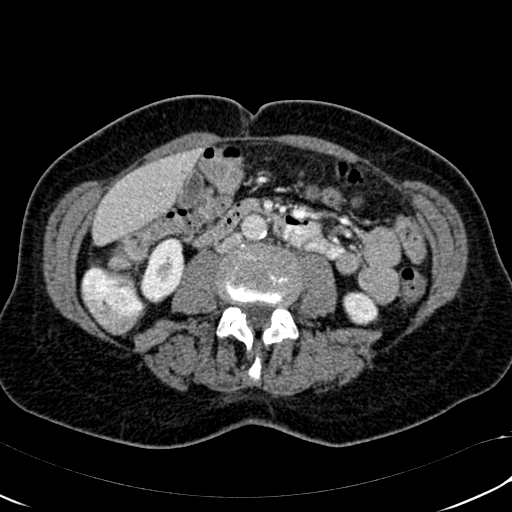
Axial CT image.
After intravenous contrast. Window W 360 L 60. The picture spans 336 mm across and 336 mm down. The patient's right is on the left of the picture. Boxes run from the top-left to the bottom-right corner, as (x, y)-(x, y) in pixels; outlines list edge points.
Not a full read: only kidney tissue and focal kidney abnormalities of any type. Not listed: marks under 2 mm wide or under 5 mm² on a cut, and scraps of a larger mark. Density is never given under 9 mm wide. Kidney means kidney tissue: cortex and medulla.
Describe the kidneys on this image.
Right kidney tissue: outline (167, 239) (175, 239) (181, 243) (184, 259) (184, 271) (177, 290) (165, 297) (159, 303) (156, 303) (144, 297) (141, 291) (141, 286) (149, 258) (155, 248); the slice crosses its lower pole. Left kidney tissue: outline (350, 293) (362, 295) (369, 299) (374, 304) (378, 311) (377, 318) (366, 323) (361, 324) (353, 323) (351, 321) (348, 312) (344, 306) (344, 298), cut through its lower pole.
No focal abnormality is marked in either kidney on this image.